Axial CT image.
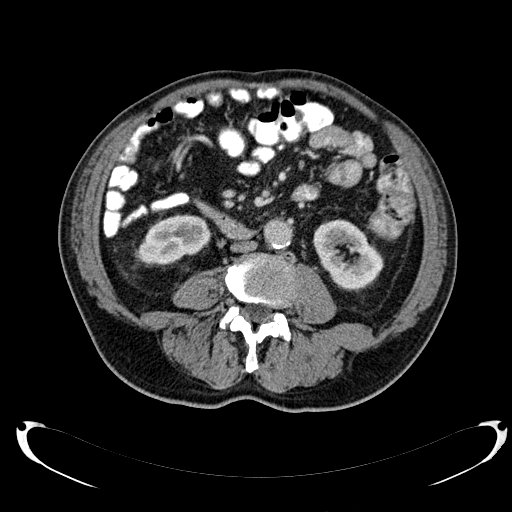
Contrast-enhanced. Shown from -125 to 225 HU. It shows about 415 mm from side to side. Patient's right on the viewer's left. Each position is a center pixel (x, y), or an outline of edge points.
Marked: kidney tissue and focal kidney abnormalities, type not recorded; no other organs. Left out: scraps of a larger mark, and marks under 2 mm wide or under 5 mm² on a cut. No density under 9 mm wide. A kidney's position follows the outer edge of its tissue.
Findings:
Right kidney tissue: outline (174, 216) (196, 216) (201, 218) (207, 223) (210, 229) (211, 239) (199, 253) (196, 255) (184, 257) (174, 264) (145, 264) (138, 258) (137, 251) (146, 233) (151, 228) (152, 230) (154, 225) (156, 225) (158, 222) (159, 223) (162, 220), at the level of its lower third. Left kidney tissue: outline (337, 220) (347, 221) (358, 227) (365, 234) (370, 245) (378, 250) (382, 259) (384, 260) (384, 265) (382, 266) (378, 278) (375, 280) (373, 284) (366, 287) (365, 289) (345, 290) (339, 287) (334, 283) (331, 278) (331, 275) (323, 268) (320, 258) (318, 257) (315, 244) (313, 243) (316, 229) (323, 223); the slice crosses its lower third.
| Finding and side | Description | Size on this cut | Attenuation | Position |
|---|---|---|---|---|
| lesion, left kidney | seen only at its margin on this cut | - | - | center (348, 267) |